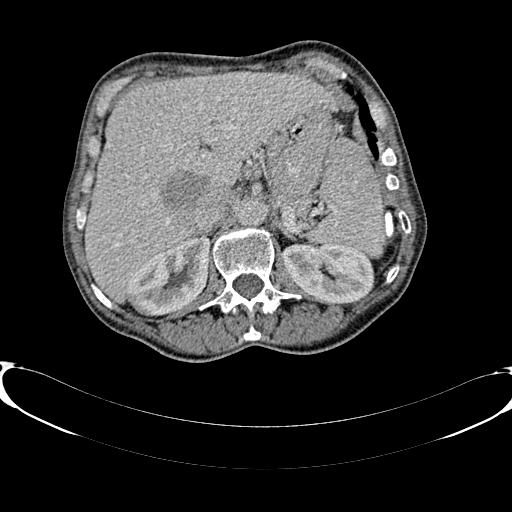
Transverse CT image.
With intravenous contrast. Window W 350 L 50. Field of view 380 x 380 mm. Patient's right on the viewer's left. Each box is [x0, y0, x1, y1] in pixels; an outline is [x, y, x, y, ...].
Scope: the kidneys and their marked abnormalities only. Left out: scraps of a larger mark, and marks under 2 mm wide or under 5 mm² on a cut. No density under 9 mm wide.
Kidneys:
Right kidney tissue: outline [193, 237, 197, 237, 198, 239, 206, 237, 210, 243, 209, 256, 207, 257, 207, 258, 209, 259, 209, 269, 207, 270, 207, 279, 205, 287, 199, 293, 194, 302, 192, 302, 189, 306, 184, 307, 182, 310, 175, 311, 171, 314, 157, 315, 156, 317, 150, 317, 151, 315, 147, 310, 140, 305, 131, 302, 131, 297, 127, 292, 127, 284, 129, 279, 135, 273, 136, 269, 145, 263, 147, 260, 149, 260, 152, 256, 157, 255, 159, 252, 165, 252, 167, 249, 174, 247, 175, 245, 180, 244, 182, 241, 186, 241, 189, 238], at the level of its upper pole. Left kidney tissue: outline [293, 245, 310, 245, 314, 247, 344, 246, 362, 254, 371, 262, 374, 269, 374, 281, 371, 291, 363, 299, 350, 304, 326, 304, 308, 295, 295, 282, 284, 263, 284, 249, 291, 247].
Focal lesion of the right kidney, at [129, 301, 152, 317]; only its edge is cut here. Right renal focal lesion, at [196, 234, 202, 240]; smaller than 5 mm in this plane.
No focal lesion is recorded in the left kidney on this cut.
Impression: two marked focal lesions on this image.